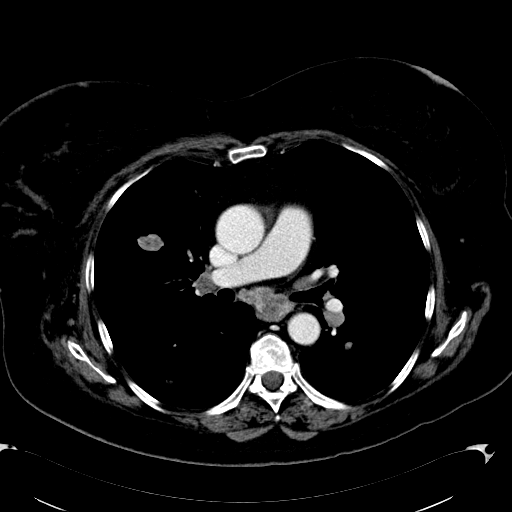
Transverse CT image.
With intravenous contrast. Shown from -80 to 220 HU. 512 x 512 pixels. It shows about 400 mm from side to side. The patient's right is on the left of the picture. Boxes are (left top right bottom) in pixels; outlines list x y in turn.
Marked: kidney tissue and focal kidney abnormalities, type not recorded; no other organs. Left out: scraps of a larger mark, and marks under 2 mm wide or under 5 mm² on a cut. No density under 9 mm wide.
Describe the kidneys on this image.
The slice lies above the level of the kidneys, by roughly 12 cm; no kidney tissue is cut.